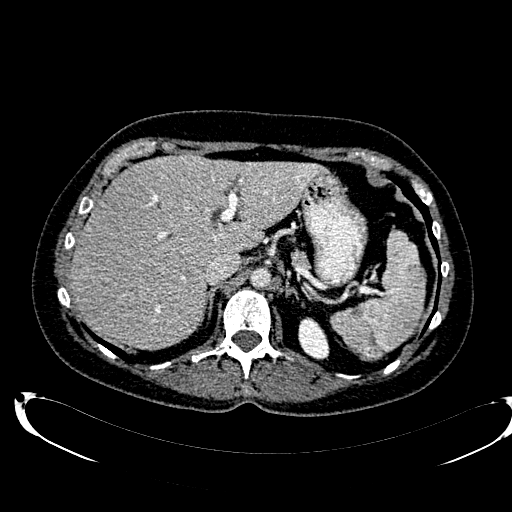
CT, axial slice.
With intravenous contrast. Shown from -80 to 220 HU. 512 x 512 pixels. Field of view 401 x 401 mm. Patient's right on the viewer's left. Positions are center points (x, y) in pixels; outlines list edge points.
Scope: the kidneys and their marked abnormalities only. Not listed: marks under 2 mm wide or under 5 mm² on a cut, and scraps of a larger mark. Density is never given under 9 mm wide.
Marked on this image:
The right kidney is not seen on this cut. Left kidney tissue: outline (305, 320) (311, 320) (315, 322) (320, 327) (325, 336) (329, 349) (326, 356) (321, 358) (314, 357) (310, 355) (301, 345) (299, 330) (302, 323), at the level of its upper third.
No abnormality is recorded in the left kidney on this cut.